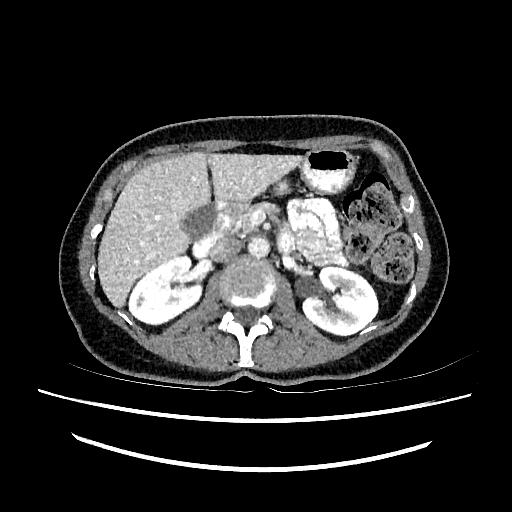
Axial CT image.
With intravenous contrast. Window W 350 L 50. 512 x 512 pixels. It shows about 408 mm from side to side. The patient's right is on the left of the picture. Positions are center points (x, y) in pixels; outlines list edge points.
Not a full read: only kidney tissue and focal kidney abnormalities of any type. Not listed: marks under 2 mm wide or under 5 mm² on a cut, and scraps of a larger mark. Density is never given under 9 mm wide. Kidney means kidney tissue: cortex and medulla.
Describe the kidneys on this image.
Right kidney tissue: outline (182, 256) (187, 256) (192, 261) (192, 266) (190, 269) (175, 276) (171, 280) (170, 287) (173, 290) (175, 290) (184, 289) (191, 285) (199, 285) (201, 286) (201, 296) (197, 301) (192, 306) (165, 322) (147, 324) (133, 315) (129, 308) (129, 297) (139, 280) (145, 274) (161, 264) (170, 259), cut through its middle third. Left kidney tissue: outline (325, 267) (338, 267) (348, 269) (351, 272) (358, 273) (367, 280) (375, 291) (375, 295) (378, 301) (377, 314) (374, 319) (369, 324) (363, 327) (358, 333) (354, 333) (352, 335) (335, 335) (312, 323) (304, 313) (303, 301) (307, 297) (320, 300) (327, 305) (331, 310) (335, 311) (337, 309) (335, 293) (339, 293) (340, 293) (338, 291) (340, 291) (329, 290) (324, 285) (321, 278) (321, 272) (322, 269), cut through its middle third.
No focal lesion is recorded in either kidney on this cut.